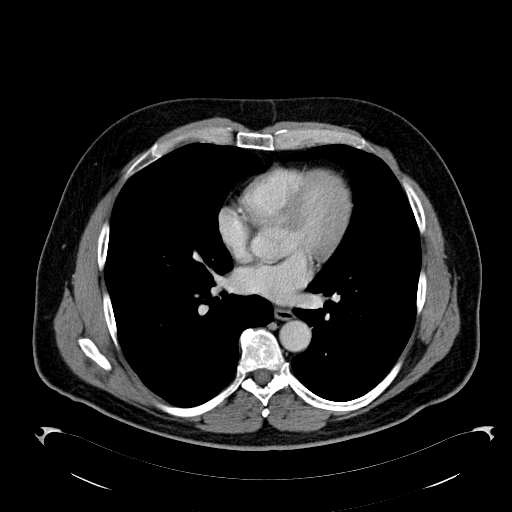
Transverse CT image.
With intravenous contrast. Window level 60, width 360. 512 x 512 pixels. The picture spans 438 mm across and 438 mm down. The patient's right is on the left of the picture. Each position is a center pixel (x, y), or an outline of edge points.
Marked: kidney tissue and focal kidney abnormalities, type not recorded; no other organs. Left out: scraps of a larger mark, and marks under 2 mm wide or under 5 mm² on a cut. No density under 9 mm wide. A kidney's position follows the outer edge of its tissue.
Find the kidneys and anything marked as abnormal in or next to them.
No kidney is on this slice, which lies about 13 cm above the level of the kidneys.